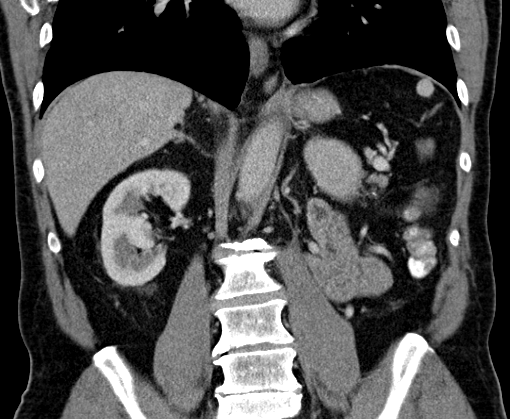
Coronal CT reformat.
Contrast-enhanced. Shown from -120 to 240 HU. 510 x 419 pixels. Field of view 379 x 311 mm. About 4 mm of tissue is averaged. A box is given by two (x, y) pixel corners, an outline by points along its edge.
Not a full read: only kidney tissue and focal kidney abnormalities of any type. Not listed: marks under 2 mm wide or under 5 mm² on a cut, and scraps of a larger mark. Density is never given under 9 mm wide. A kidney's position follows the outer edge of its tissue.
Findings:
Right kidney tissue: (98, 167)-(192, 288). There is no left kidney.
No abnormality is recorded in the right kidney on this cut.